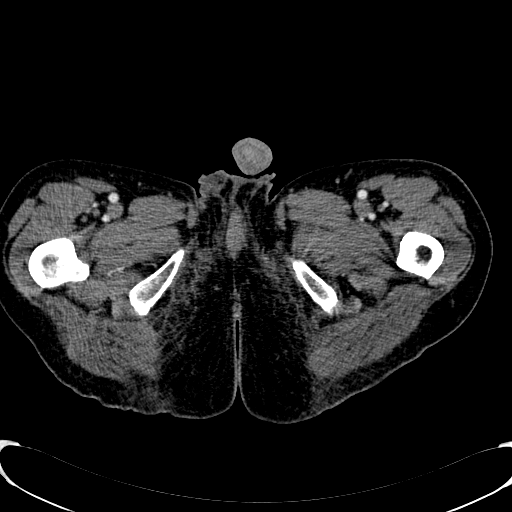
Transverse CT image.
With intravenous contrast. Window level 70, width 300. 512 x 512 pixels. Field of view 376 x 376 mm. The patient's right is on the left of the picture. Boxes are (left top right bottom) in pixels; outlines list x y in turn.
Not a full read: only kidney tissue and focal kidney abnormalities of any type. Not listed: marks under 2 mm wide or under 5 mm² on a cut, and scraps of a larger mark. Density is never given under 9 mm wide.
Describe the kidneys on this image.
No kidney is on this slice, which lies roughly 23 cm below the level of the kidneys.